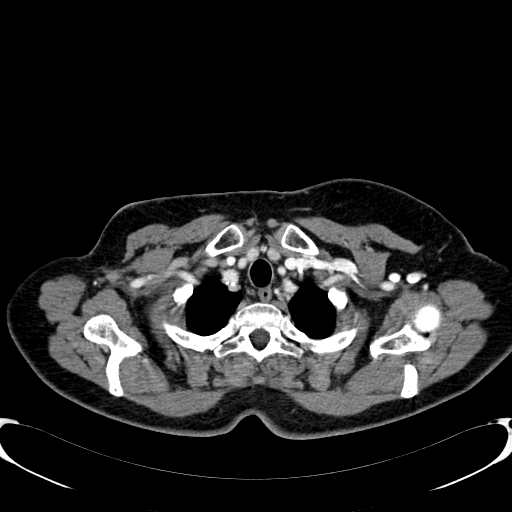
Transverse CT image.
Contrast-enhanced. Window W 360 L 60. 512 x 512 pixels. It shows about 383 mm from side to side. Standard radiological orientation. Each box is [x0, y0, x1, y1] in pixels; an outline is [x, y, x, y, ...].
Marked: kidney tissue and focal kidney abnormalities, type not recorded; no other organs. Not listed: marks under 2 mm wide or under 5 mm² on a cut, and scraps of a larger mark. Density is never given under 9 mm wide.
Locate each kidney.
This slice is roughly 25 cm above the level of the kidneys and shows no kidney.
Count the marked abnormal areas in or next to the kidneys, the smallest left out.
None.